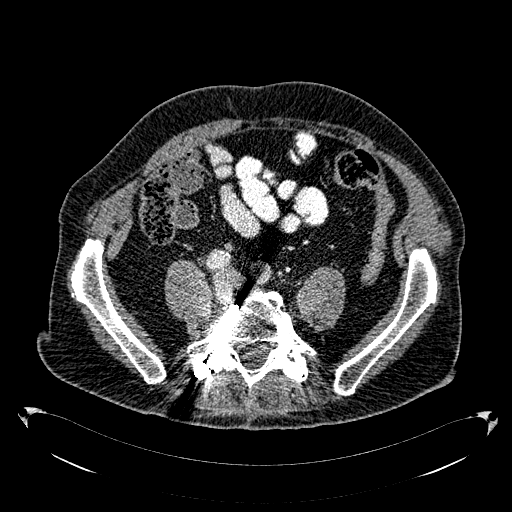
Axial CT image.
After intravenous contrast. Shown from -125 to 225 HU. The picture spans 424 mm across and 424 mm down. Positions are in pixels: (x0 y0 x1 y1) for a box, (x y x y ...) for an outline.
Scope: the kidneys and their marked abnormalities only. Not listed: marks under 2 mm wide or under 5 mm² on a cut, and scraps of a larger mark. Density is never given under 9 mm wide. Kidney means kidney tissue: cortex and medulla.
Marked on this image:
No kidney is on this slice, which lies roughly 5 cm below the level of the kidney.